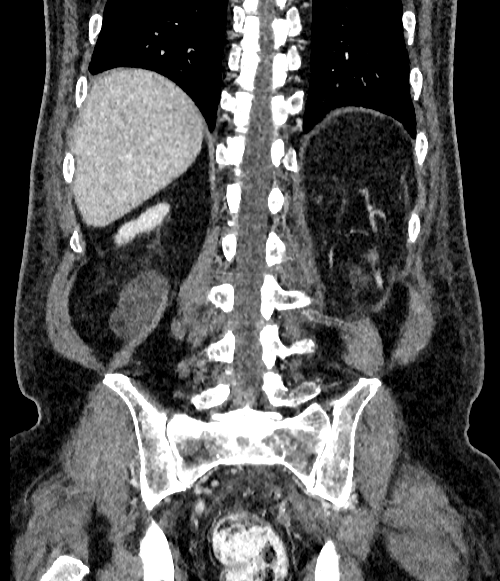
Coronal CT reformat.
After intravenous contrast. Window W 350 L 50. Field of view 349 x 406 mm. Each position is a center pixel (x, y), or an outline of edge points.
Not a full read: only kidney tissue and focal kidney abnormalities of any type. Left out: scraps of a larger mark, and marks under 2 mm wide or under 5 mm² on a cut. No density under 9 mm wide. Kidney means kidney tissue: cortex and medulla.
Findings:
Right kidney tissue: outline (159, 204) (167, 204) (169, 208) (163, 217) (161, 223) (152, 227) (149, 230) (143, 230) (138, 232) (135, 236) (126, 242) (119, 243) (116, 240) (117, 234) (122, 230) (123, 227) (128, 224) (135, 223) (148, 210) (155, 208). No left kidney tissue is outlined on this cut, only the focal lesion.
| Finding and side | Description | Size on this cut | Attenuation | Position |
|---|---|---|---|---|
| focal lesion, left kidney | only its edge is cut here | - | - | center (373, 256) |
No focal abnormality is marked in the right kidney on this image.